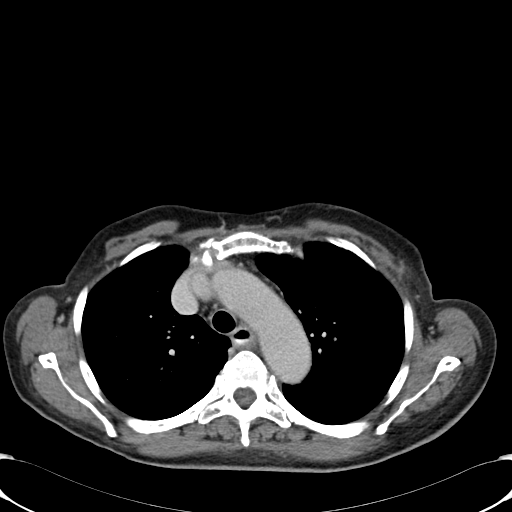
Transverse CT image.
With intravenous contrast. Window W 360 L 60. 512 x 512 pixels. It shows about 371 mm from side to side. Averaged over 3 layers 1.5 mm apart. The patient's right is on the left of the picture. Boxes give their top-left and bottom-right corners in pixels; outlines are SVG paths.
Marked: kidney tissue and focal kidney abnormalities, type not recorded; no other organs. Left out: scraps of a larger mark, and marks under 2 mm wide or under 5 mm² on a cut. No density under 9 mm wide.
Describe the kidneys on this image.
This slice is roughly 22 cm above the level of the kidneys and shows no kidney.